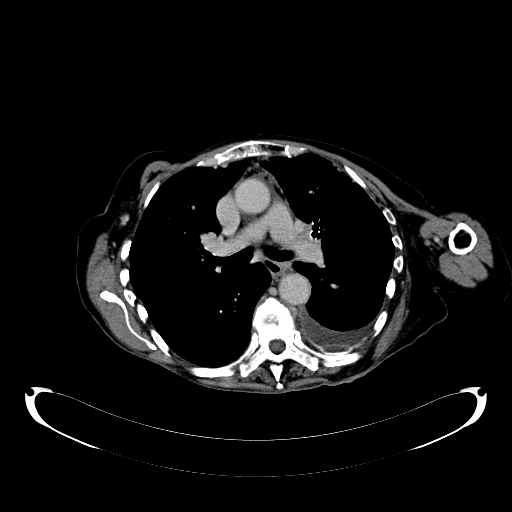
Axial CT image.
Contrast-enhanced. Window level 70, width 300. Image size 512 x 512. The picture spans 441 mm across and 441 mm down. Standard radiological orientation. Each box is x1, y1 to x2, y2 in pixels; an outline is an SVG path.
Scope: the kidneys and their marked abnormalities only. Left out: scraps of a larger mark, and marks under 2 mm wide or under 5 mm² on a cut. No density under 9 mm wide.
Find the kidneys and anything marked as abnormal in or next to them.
The slice lies above the level of the kidneys, by about 13 cm; no kidney tissue is cut.